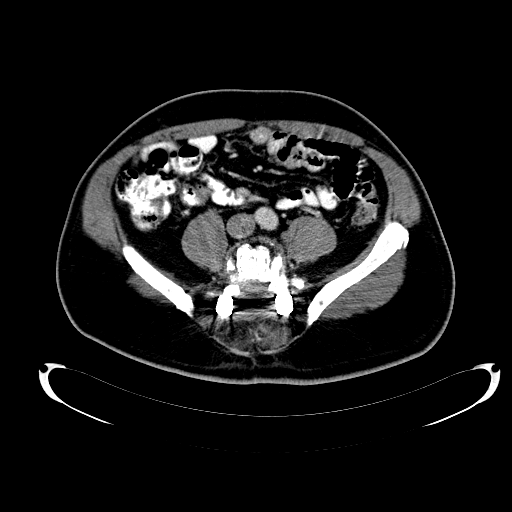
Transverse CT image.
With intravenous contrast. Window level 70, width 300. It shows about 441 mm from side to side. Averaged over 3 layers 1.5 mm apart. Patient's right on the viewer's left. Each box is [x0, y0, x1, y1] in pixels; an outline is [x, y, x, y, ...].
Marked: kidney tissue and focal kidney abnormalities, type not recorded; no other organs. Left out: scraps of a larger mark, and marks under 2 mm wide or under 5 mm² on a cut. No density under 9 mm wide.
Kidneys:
This slice is roughly 4 cm below the level of the kidneys and shows no kidney.